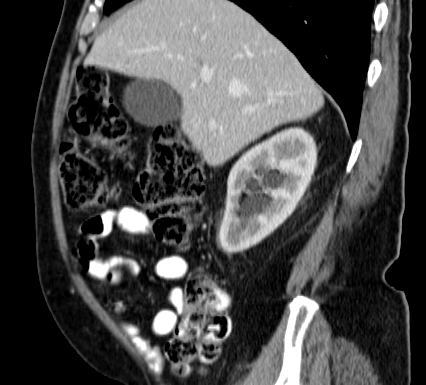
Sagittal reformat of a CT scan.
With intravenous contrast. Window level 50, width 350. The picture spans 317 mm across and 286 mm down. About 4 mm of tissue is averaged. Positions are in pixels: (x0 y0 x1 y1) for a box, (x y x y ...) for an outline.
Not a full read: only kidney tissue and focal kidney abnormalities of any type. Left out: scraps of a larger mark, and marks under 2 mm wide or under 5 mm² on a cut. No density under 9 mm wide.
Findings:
Right kidney (216 126 319 256).
No focal lesion is recorded in the right kidney on this cut.